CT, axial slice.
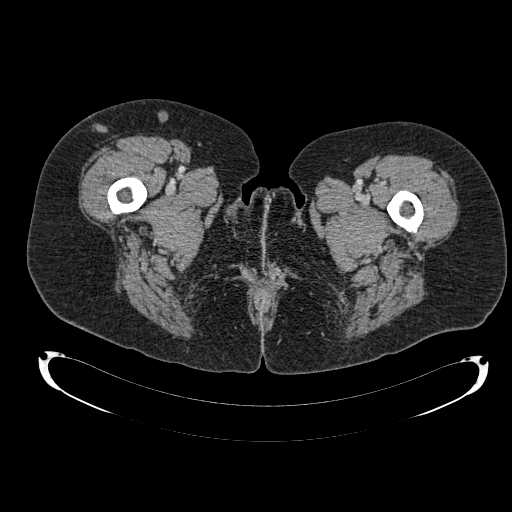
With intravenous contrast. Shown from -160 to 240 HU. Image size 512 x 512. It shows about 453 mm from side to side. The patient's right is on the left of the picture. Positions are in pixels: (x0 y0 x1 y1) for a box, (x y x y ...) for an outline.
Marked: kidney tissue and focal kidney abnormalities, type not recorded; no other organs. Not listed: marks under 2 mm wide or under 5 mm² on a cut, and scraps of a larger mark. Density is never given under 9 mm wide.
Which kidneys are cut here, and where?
No kidney is on this slice, which lies roughly 24 cm below the level of the kidneys.
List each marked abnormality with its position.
None.